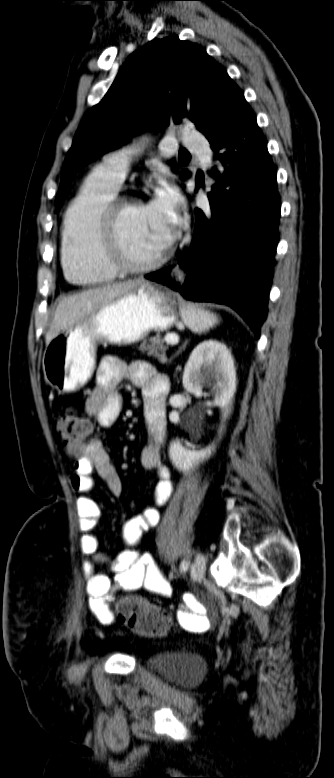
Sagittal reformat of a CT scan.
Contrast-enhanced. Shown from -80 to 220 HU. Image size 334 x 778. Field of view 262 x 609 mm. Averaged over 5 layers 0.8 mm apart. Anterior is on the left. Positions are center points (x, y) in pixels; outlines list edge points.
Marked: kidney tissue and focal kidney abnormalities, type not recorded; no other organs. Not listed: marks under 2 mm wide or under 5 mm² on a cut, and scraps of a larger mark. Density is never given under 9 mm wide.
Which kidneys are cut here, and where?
Left kidney tissue: in two parts, outline (174, 439) (179, 439) (184, 446) (190, 448) (192, 450) (197, 450) (203, 447) (207, 447) (212, 444) (214, 446) (214, 451) (212, 455) (205, 461) (201, 461) (195, 465) (192, 469) (189, 469) (183, 473) (172, 464) (168, 452) (170, 447) (170, 443) and outline (208, 339) (216, 339) (224, 343) (230, 349) (236, 367) (236, 392) (233, 398) (231, 413) (227, 419) (223, 420) (221, 411) (214, 403) (213, 391) (209, 386) (206, 386) (203, 392) (199, 395) (193, 395) (188, 392) (182, 384) (182, 376) (184, 374) (185, 365) (190, 354) (199, 343).
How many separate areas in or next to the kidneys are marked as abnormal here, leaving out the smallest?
None.
No focal abnormality is marked in the left kidney on this image.